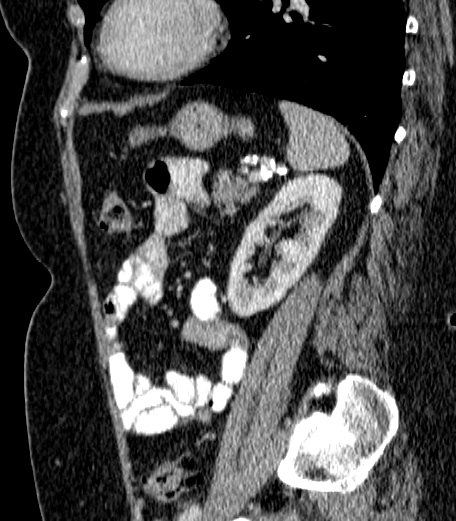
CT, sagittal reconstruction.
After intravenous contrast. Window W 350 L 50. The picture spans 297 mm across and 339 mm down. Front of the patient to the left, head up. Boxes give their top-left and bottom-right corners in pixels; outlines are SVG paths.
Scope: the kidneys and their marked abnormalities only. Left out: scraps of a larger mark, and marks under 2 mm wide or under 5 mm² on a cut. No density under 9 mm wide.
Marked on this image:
Left kidney tissue: outline M311 173L326 175L337 182L342 189L338 214L336 216L335 221L325 235L324 242L319 248L318 255L315 258V260L311 262L304 274L301 276V278L288 290L284 297L272 307H268L264 311H259L247 318H241L237 316L232 311V308L228 304L227 300L228 277L230 275V266L232 264L233 257L242 241L245 229L248 224H250L254 219H256L261 212L268 207L271 201L275 199L279 192L288 185L287 183L290 180L302 178Z.
The left kidney shows no marked lesion here.